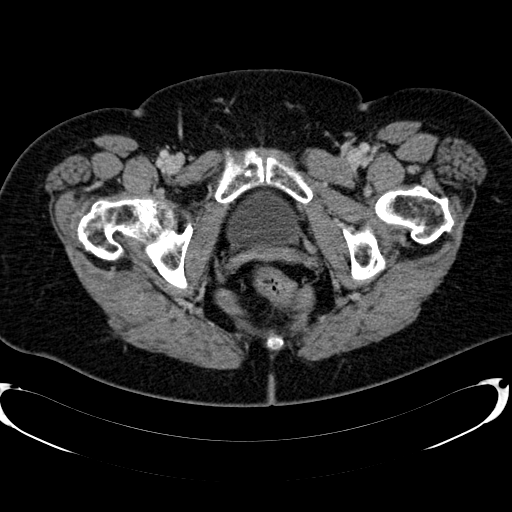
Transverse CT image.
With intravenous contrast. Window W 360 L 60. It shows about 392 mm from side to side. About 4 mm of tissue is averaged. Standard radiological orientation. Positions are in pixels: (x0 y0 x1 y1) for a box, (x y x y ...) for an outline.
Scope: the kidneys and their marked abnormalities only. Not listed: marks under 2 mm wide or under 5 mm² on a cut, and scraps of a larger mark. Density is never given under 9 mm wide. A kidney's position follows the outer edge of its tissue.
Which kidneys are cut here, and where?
The slice lies below the level of the kidneys, by about 18 cm; no kidney tissue is cut.
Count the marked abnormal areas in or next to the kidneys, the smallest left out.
None.